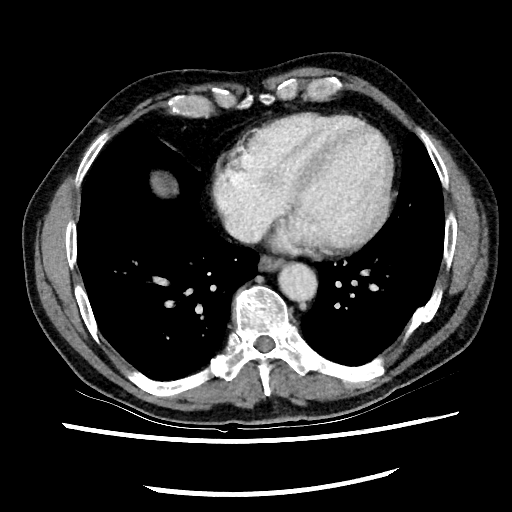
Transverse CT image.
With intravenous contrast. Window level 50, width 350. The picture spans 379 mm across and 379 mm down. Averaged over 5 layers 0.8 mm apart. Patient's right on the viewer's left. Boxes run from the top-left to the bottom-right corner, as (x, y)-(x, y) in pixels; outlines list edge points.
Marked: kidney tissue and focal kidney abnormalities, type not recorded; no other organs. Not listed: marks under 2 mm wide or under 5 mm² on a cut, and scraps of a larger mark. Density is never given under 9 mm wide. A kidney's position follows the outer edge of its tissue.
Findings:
No kidney is on this slice, which lies about 10 cm above the level of the kidneys.